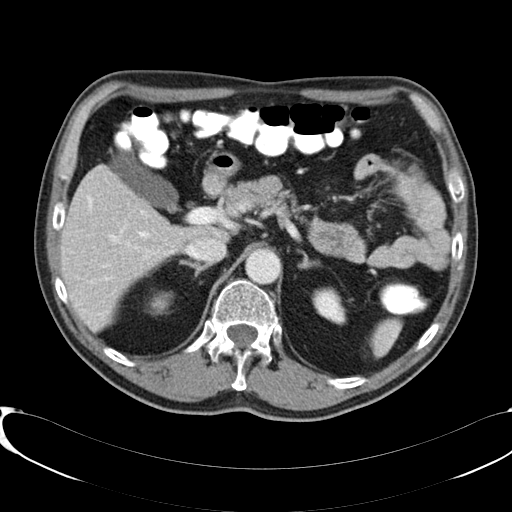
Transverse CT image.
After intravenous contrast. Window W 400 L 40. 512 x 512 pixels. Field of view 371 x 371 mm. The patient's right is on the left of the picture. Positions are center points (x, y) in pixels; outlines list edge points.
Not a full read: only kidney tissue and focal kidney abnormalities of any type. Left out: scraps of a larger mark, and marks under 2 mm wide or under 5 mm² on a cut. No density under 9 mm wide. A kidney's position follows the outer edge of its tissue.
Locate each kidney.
Right kidney tissue: center (161, 301). Left kidney tissue: outline (320, 290) (331, 290) (334, 291) (337, 294) (339, 299) (339, 304) (342, 306) (342, 310) (344, 311) (344, 316) (345, 317) (344, 322) (335, 323) (332, 320) (327, 319) (326, 317) (320, 315) (317, 312) (315, 303) (313, 302) (313, 298) (315, 297) (315, 294) (317, 291), at the level of its upper pole.
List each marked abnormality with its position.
No lesion is recorded in either kidney on this cut.